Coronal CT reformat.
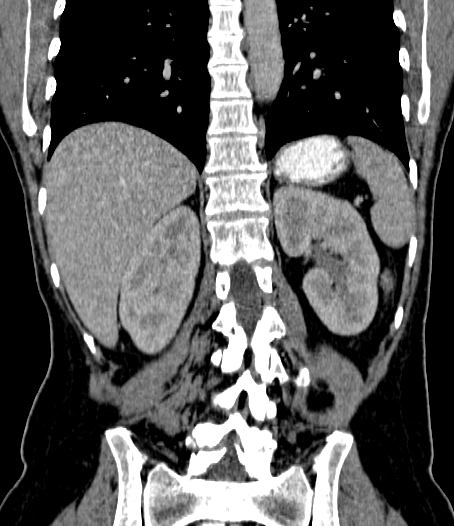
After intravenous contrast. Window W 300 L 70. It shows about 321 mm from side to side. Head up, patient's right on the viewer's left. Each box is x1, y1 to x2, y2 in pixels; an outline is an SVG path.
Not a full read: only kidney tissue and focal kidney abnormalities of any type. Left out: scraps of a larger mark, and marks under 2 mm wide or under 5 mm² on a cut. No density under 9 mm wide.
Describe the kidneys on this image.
Right kidney x1=117 y1=204 x2=203 y2=354. Left kidney tissue: x1=271 y1=185 x2=382 y2=337.
No focal lesion is recorded in either kidney on this cut.